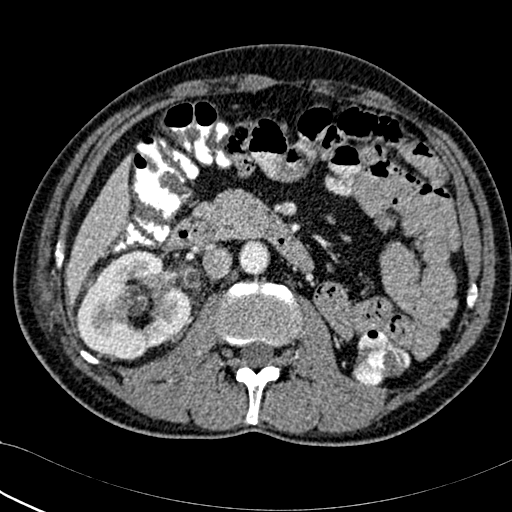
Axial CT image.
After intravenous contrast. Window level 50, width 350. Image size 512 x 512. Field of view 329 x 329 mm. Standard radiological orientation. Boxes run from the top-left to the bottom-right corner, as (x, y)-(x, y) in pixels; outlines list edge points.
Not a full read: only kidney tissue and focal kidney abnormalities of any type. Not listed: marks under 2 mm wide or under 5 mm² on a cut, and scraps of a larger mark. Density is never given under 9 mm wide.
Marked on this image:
Right kidney tissue: outline (136, 250) (147, 251) (156, 257) (154, 258) (158, 260) (160, 257) (160, 261) (162, 262) (161, 273) (164, 273) (164, 291) (160, 290) (161, 288) (158, 285) (155, 286) (154, 283) (145, 288) (143, 286) (144, 283) (142, 281) (127, 282) (121, 292) (120, 318) (122, 323) (131, 330) (148, 329) (153, 324) (155, 317) (160, 317) (166, 320) (168, 323) (170, 323) (172, 321) (171, 316) (173, 315) (172, 311) (179, 310) (176, 310) (178, 304) (177, 302) (171, 302) (169, 300) (166, 300) (165, 296) (168, 293) (166, 290) (168, 289) (173, 290) (176, 288) (178, 292) (184, 296) (188, 296) (188, 300) (190, 302) (190, 313) (186, 325) (171, 338) (165, 339) (159, 345) (150, 347) (145, 354) (137, 357) (132, 357) (132, 359) (127, 359) (105, 354) (103, 352) (95, 351) (92, 348) (90, 348) (84, 342) (81, 337) (80, 330) (78, 330) (77, 314) (80, 310) (82, 301) (94, 287) (97, 278) (111, 264) (118, 260) (123, 254) (132, 253). There is no left kidney.
The right kidney has an abnormality of 26 x 19 mm, medial part, outline (159, 285) (161, 290) (167, 291) (168, 294) (166, 296) (164, 296) (162, 297) (163, 298) (166, 298) (167, 300) (170, 300) (172, 302) (173, 301) (178, 302) (177, 308) (175, 309) (179, 311) (173, 311) (172, 312) (173, 316) (171, 317) (172, 317) (171, 323) (167, 323) (165, 320) (159, 317) (152, 316) (150, 314) (150, 311) (152, 310) (153, 307) (152, 294) (154, 291) (154, 286); mean about 70 HU, hypodense to the adjacent parenchyma (140 HU).